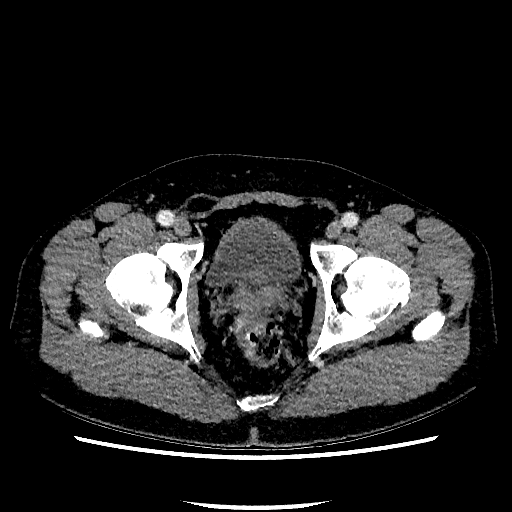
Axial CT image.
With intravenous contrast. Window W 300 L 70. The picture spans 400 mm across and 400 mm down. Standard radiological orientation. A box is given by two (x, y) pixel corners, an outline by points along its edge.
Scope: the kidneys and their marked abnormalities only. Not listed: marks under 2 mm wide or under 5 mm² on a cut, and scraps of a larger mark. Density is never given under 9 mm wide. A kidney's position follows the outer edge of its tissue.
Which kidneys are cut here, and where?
No kidney is on this slice, which lies about 19 cm below the level of the kidneys.
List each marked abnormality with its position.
None.